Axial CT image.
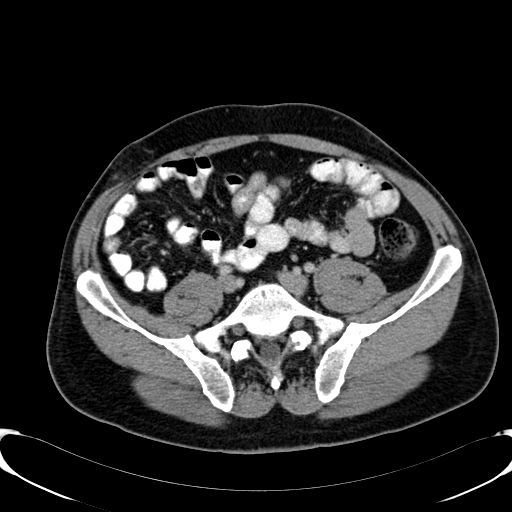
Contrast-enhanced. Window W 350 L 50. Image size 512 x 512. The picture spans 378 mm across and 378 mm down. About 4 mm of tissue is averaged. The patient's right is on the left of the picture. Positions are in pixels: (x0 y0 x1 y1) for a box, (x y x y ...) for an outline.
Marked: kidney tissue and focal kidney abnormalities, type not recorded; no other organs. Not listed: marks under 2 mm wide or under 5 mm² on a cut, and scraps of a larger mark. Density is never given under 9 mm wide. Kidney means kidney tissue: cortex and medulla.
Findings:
This slice is about 4 cm below the level of the kidney and shows no kidney.